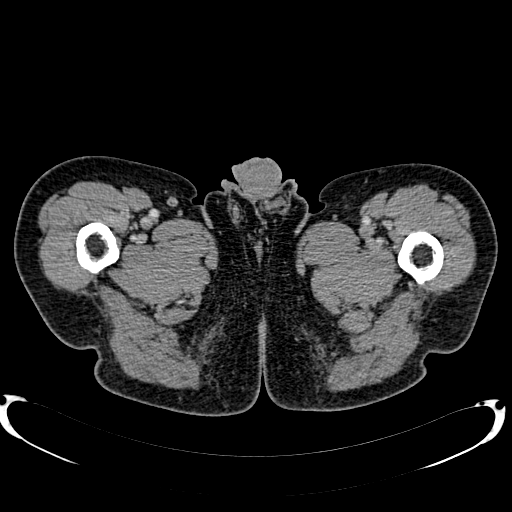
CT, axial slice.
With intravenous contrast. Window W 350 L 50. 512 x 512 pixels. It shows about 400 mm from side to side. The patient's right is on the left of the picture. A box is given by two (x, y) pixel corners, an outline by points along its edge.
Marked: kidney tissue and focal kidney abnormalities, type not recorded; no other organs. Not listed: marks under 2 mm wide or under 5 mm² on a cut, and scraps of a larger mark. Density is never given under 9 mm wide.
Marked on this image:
This slice is about 26 cm below the level of the kidneys and shows no kidney.